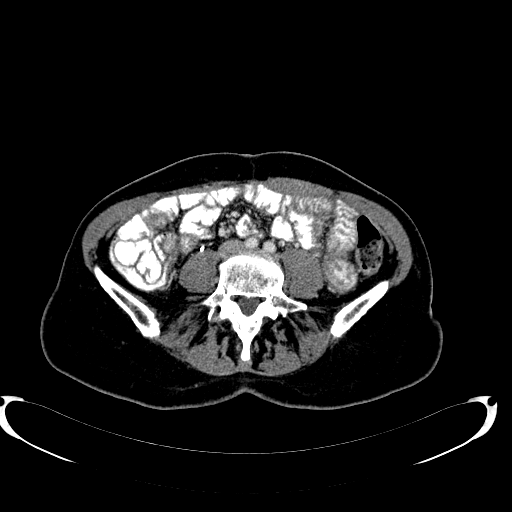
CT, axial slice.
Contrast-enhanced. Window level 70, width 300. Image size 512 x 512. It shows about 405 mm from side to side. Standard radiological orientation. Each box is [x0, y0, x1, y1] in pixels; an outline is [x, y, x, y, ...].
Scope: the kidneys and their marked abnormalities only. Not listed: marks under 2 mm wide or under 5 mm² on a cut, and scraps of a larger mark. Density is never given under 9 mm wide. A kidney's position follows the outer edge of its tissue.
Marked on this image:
The slice lies below the level of the kidney, by about 4 cm; no kidney tissue is cut.